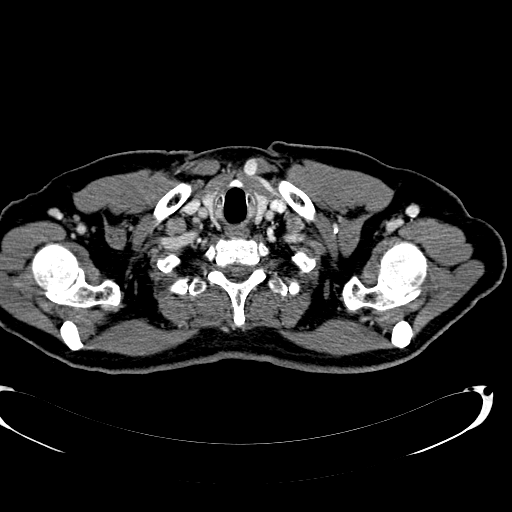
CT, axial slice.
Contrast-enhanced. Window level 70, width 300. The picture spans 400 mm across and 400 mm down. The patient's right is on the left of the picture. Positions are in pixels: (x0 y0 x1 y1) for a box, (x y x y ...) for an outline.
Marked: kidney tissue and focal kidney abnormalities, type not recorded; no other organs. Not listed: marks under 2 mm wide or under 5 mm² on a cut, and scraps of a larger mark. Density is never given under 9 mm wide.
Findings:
No kidney is on this slice, which lies roughly 30 cm above the level of the kidney.